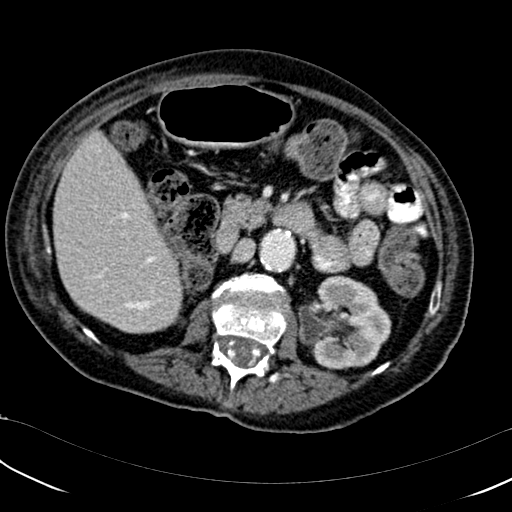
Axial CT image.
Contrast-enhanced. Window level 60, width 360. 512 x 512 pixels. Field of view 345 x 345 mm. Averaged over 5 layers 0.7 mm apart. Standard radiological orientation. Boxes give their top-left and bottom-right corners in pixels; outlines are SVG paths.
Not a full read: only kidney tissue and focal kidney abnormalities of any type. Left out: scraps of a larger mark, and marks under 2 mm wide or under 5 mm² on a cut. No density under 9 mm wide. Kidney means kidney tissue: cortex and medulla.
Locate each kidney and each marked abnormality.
The right kidney is absent. Left kidney tissue: outline M332 276L347 277L355 280L356 282L362 283L363 285L370 288L377 297L378 305L389 316L391 322V331L389 338L378 351L377 358L370 364L366 365L365 367L329 369L316 361L315 344L319 340H323L325 337H334L340 341L342 346L345 347L346 345L343 343V340H346L355 330V329L352 326L346 324L347 318L350 315V311L346 307H339L342 306L334 304H324L319 298V288L321 287L322 283L328 277Z.
No focal abnormality is recorded in the left kidney on this cut.